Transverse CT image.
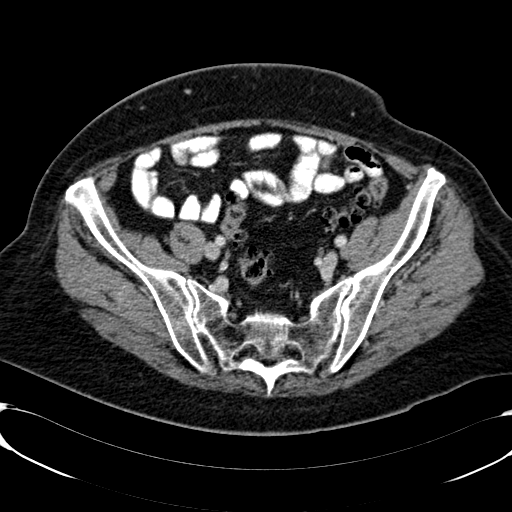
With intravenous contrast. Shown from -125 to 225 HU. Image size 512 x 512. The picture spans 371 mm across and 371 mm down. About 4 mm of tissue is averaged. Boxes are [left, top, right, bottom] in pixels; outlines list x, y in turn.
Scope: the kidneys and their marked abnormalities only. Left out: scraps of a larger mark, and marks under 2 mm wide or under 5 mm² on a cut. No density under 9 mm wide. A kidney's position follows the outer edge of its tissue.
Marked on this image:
No kidney is on this slice, which lies about 9 cm below the level of the kidneys.